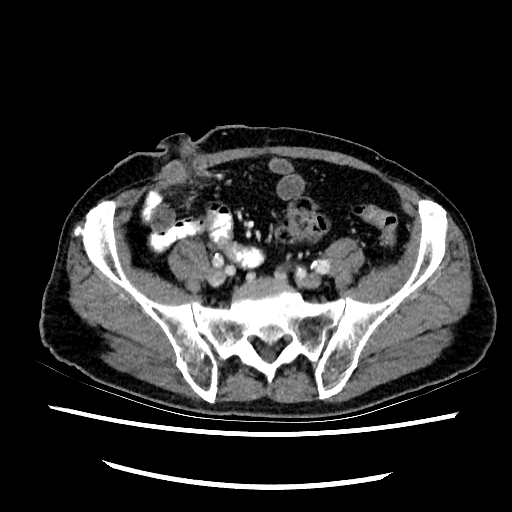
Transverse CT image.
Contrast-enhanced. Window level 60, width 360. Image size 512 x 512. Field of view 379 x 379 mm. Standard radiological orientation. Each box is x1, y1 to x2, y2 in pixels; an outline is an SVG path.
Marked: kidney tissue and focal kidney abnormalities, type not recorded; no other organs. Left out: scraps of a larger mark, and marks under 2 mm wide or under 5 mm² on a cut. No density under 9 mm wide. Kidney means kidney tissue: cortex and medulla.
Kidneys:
The slice lies below the level of the kidneys, by about 9 cm; no kidney tissue is cut.